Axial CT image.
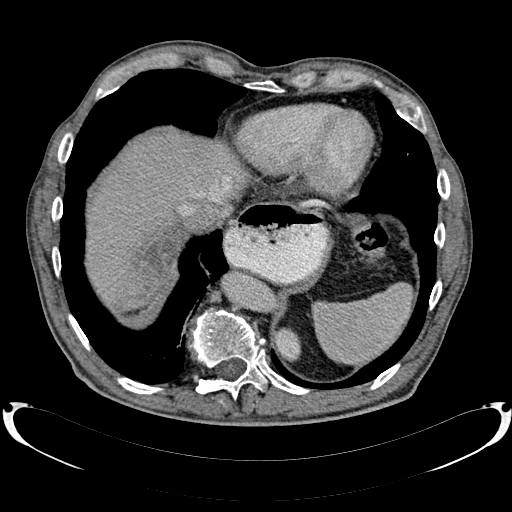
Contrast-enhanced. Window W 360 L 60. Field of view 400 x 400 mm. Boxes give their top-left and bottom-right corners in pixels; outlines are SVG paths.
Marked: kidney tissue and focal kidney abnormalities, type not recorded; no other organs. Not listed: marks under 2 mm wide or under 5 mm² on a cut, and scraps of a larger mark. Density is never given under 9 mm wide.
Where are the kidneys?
The right kidney is not seen on this cut. The left renal parenchyma is at x1=276 y1=328 x2=302 y2=363, at the level of its upper pole.
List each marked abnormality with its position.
No lesion is recorded in the left kidney on this cut.